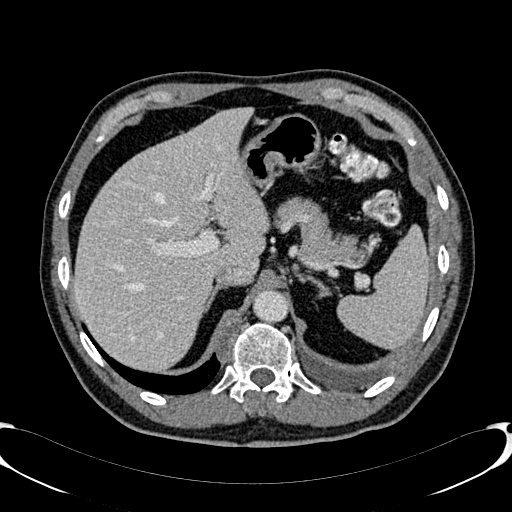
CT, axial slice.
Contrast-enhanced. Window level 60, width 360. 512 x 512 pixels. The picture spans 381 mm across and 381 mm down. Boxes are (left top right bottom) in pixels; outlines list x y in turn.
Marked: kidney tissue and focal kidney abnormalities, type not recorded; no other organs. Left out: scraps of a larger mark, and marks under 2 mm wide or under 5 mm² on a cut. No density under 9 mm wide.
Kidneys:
This slice is about 3 cm above the level of the kidneys and shows no kidney.